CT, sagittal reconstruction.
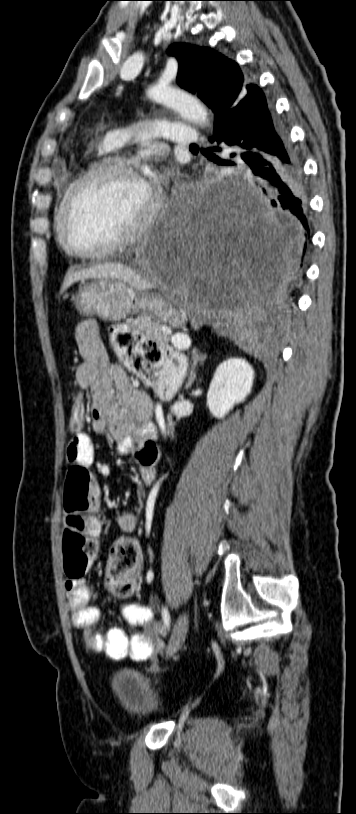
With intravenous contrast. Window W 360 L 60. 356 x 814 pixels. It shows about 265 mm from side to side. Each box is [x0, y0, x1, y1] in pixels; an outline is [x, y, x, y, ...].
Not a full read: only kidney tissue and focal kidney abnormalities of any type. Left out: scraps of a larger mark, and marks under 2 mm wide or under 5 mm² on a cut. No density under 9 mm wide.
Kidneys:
Left kidney [205, 357, 255, 421].
No focal abnormality is marked in the left kidney on this image.